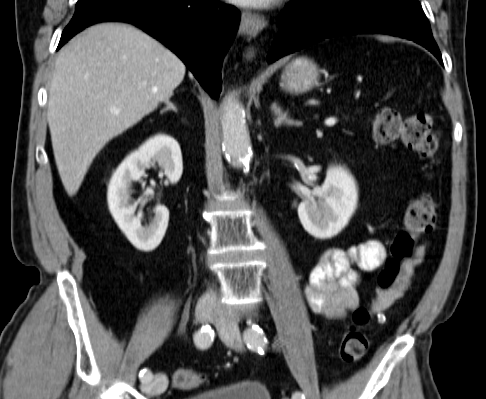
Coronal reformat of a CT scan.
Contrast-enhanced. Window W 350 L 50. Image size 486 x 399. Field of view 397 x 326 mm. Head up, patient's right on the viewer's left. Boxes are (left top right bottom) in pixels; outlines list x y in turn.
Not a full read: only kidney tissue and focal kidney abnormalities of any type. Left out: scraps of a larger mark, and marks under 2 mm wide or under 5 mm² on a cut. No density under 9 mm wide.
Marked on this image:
Right kidney (105 132 185 254). Left kidney tissue: (296 163 359 242).
The right kidney has a lesion of 7 by 5 mm, at (126 198 137 206).
No focal abnormality is marked in the left kidney on this image.